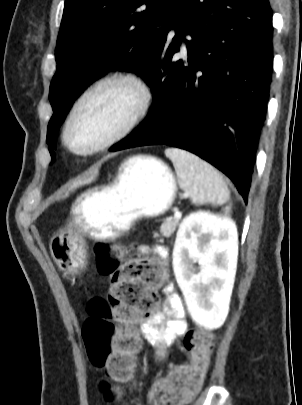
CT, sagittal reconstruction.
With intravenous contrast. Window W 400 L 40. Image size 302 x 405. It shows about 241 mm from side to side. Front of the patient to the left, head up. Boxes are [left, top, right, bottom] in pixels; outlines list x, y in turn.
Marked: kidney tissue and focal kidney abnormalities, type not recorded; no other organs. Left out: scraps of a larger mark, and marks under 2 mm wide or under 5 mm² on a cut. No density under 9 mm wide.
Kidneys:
Left kidney tissue: outline [198, 210, 207, 210, 223, 218, 231, 219, 237, 229, 239, 240, 236, 276, 234, 286, 232, 289, 231, 302, 228, 314, 223, 324, 216, 329, 206, 329, 196, 325, 189, 314, 187, 306, 185, 304, 185, 300, 182, 295, 182, 290, 174, 275, 174, 244, 179, 229, 179, 225, 186, 216].
The left kidney shows no marked abnormality here.